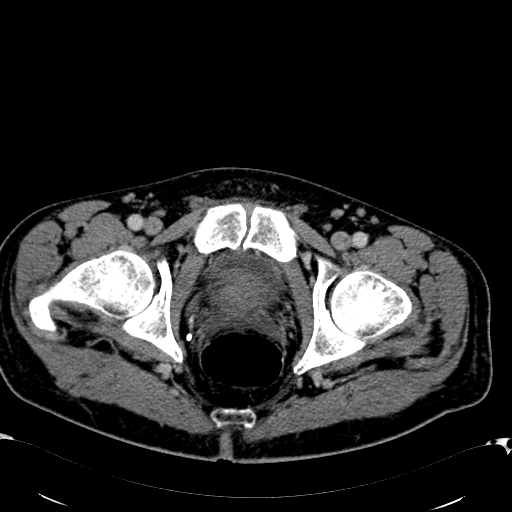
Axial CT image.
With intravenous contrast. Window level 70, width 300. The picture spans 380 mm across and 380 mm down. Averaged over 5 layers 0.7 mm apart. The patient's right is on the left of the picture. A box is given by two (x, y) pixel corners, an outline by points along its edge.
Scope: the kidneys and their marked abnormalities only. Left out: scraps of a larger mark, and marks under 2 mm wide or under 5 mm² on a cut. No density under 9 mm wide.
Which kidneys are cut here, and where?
This slice is about 11 cm below the level of the kidneys and shows no kidney.
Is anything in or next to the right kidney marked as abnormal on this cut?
No.
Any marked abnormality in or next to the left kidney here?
No.